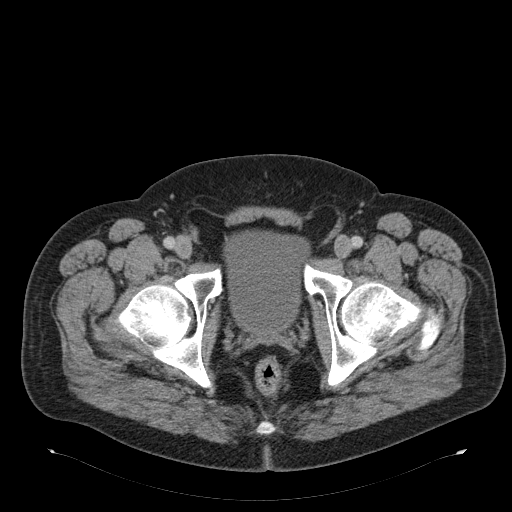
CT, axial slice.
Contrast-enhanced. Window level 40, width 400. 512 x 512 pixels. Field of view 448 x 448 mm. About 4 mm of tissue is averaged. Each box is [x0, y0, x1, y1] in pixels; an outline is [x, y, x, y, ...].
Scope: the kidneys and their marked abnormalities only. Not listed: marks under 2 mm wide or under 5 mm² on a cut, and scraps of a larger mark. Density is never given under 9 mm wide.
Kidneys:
No kidney is on this slice, which lies about 22 cm below the level of the kidneys.